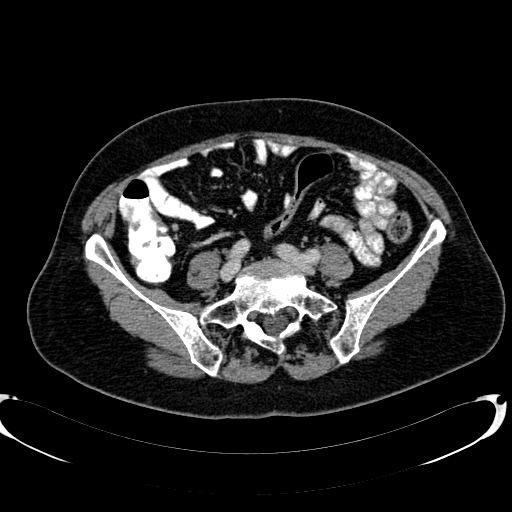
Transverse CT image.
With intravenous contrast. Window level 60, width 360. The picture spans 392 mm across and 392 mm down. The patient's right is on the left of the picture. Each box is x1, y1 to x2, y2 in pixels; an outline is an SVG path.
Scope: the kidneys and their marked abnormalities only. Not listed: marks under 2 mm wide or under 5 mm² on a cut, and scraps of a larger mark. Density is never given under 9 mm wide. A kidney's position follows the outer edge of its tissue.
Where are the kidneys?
The slice lies below the level of the kidneys, by about 5 cm; no kidney tissue is cut.
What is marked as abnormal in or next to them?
None.